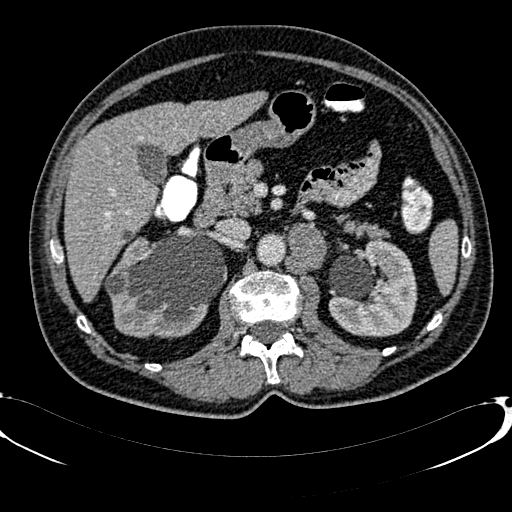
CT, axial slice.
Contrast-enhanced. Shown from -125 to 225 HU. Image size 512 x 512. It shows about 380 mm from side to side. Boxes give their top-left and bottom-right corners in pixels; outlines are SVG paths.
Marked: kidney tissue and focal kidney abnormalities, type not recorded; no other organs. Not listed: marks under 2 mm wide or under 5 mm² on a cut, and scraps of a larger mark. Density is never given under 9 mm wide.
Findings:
Right kidney tissue: outline M138 238H145L148 241L151 253L141 260L132 270L131 278L129 280V293L136 299L137 304L141 307L149 310L162 309L165 315L169 318H181L190 313L193 307L206 305L207 308L205 316L199 325L189 333L184 335H176L174 337L158 336L143 338L125 334L121 332L115 325L113 308L111 300L108 295L110 293L114 295L121 293L126 287V283L125 279L120 273L114 276H111L110 273L116 268L128 246Z; the slice crosses its mid portion. Left kidney tissue: outline M377 240H383L386 243L395 245L401 251L406 253L408 259L411 261L412 268L414 269L417 288L416 309L410 326L407 329H405L402 333L384 335L383 337L350 333L335 321L329 309L330 300L334 296L350 298L356 300L357 302H361L365 305H367L368 303L374 302L375 299L379 296L383 295V293L380 291V288L387 281V276L383 274L379 265L371 264V262L366 257L365 253L366 245L371 241Z; the slice crosses its mid portion.
18 mm focal abnormality of the right kidney, anterolateral part, at x1=104 y1=272 x2=127 y2=296; mean about 5 HU, close to water in density, hypodense to the adjacent parenchyma (75 HU).
No focal abnormality is marked in the left kidney on this image.